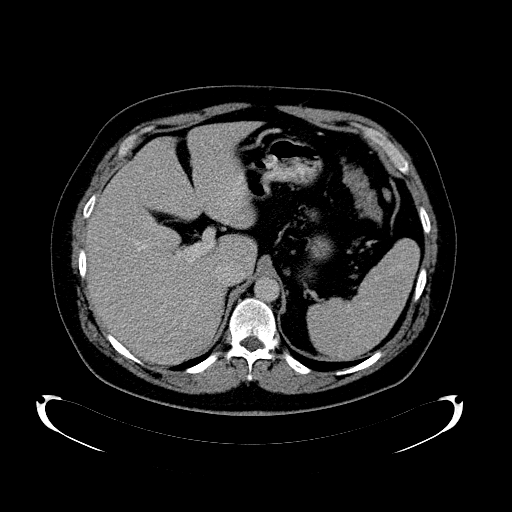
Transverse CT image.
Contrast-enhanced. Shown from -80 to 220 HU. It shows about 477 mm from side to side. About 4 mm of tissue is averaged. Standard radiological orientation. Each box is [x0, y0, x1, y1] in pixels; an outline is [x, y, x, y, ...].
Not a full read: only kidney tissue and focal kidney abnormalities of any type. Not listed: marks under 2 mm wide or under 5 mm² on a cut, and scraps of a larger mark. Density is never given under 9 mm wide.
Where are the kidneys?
This slice is less than 3 cm above the level of the kidneys and shows no kidney.
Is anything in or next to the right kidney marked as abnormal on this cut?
No.
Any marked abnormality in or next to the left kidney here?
No.